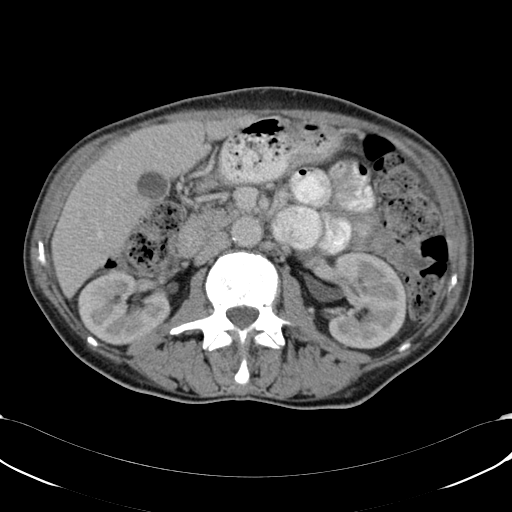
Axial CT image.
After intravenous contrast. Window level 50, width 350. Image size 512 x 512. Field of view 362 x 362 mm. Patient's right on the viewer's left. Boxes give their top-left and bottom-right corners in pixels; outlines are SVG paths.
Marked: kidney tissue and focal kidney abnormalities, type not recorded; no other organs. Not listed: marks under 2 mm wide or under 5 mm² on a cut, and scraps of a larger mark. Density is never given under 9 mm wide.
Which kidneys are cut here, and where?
The right renal parenchyma is at x1=76 y1=271 x2=172 y2=346. The left renal parenchyma is at x1=327 y1=251 x2=408 y2=351, cut through its middle third.
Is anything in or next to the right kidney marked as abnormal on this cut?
No. No focal lesion is recorded in the right kidney on this cut.
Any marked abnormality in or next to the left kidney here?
No. No focal lesion is recorded in the left kidney on this cut.